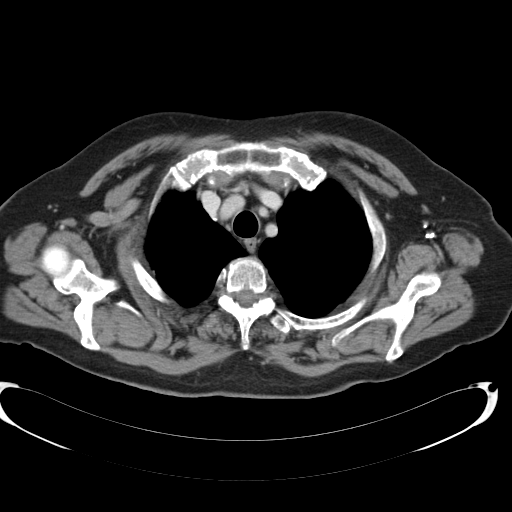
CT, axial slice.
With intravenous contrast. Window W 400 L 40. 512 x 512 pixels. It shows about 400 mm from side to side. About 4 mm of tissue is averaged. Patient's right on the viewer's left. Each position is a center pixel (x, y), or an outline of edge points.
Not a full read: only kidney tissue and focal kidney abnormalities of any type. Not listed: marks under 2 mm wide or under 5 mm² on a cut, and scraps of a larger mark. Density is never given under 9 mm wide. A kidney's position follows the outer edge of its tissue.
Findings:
No kidney is on this slice, which lies about 26 cm above the level of the kidneys.